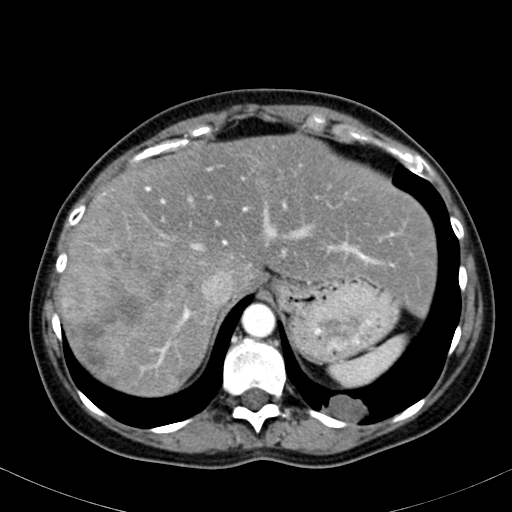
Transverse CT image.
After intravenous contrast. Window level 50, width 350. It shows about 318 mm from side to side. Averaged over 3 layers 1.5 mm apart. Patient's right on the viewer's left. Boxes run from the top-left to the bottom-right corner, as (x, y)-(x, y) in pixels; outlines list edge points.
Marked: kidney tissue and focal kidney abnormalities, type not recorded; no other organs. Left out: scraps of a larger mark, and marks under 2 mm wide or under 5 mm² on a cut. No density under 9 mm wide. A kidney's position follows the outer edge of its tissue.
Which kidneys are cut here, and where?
No kidney is on this slice, which lies about 3 cm above the level of the kidneys.
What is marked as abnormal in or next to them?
None.